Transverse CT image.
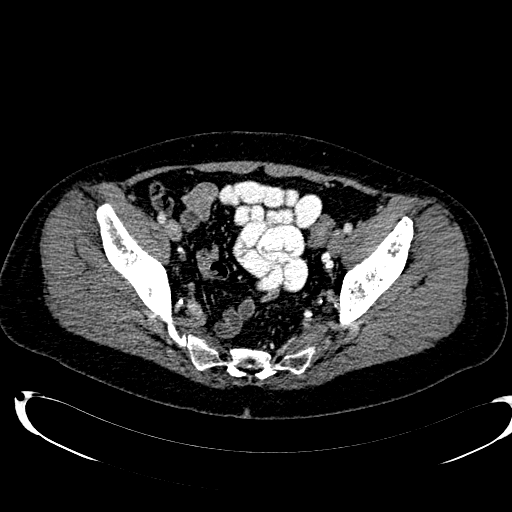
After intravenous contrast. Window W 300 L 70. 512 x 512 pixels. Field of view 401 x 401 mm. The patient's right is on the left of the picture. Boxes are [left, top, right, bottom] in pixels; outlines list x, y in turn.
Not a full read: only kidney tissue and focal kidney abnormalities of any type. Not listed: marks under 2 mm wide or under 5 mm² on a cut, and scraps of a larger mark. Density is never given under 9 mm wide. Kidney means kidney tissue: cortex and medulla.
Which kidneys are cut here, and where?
The slice lies below the level of the kidneys, by roughly 8 cm; no kidney tissue is cut.
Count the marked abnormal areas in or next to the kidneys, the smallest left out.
None.